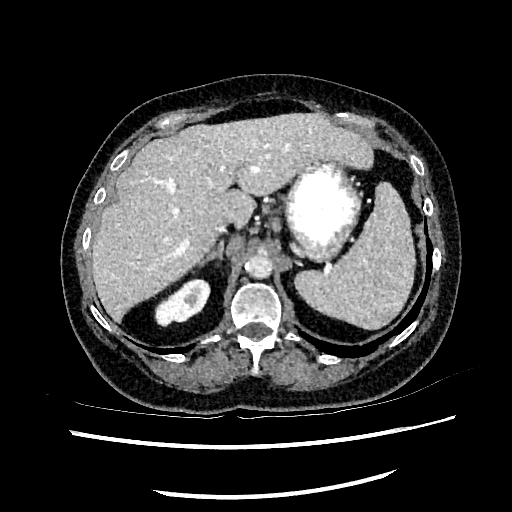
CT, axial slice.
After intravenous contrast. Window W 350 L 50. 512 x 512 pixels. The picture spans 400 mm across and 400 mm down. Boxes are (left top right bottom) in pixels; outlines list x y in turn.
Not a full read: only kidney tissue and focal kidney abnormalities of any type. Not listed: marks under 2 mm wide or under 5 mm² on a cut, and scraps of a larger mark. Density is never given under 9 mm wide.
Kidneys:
Right kidney (155 277 213 328); the slice crosses its upper pole. No left kidney on this image.
The right kidney shows no marked abnormality here.